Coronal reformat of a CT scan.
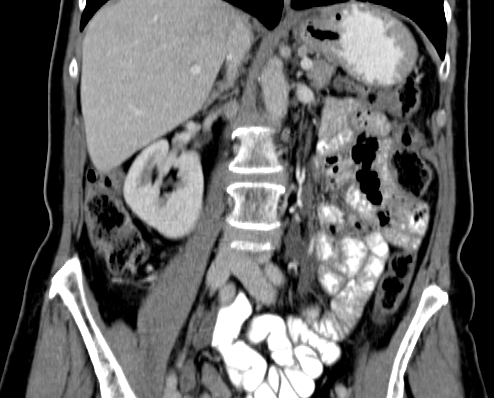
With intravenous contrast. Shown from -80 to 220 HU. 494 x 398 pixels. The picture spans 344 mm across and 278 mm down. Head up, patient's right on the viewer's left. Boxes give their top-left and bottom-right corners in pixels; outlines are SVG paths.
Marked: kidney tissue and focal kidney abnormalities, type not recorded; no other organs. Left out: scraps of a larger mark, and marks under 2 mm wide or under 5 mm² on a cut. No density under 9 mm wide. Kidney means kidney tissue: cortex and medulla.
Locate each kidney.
Right kidney x1=121 y1=137 x2=206 y2=240. The left kidney is not seen on this cut.
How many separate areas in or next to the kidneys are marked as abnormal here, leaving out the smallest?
None to list on this cut.